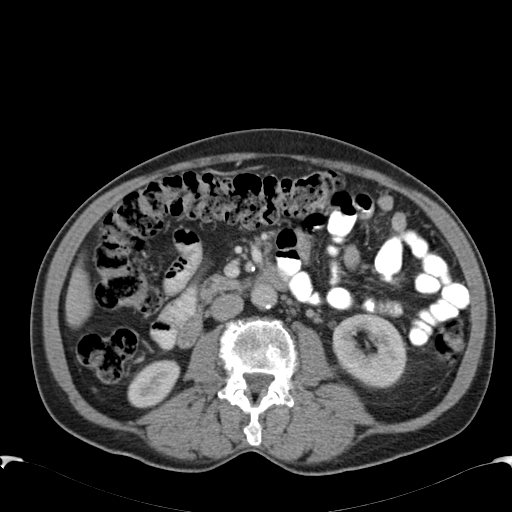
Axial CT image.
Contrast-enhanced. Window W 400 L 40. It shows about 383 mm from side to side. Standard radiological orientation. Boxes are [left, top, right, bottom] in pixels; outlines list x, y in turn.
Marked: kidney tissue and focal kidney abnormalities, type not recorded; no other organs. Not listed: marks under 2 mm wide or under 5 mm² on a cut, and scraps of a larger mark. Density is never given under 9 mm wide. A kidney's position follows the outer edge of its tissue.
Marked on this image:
Right kidney tissue: outline [158, 361, 170, 361, 177, 363, 180, 368, 179, 376, 175, 381, 170, 393, 164, 399, 151, 407, 137, 407, 130, 402, 128, 398, 130, 385, 143, 369]; the slice crosses its lower pole. Left kidney tissue: outline [360, 314, 376, 315, 384, 319, 397, 330, 404, 341, 407, 351, 407, 363, 403, 368, 399, 380, 393, 385, 379, 388, 372, 384, 369, 384, 353, 375, 345, 369, 339, 362, 339, 359, 333, 348, 334, 331, 343, 320].
No focal abnormality is marked in either kidney on this image.